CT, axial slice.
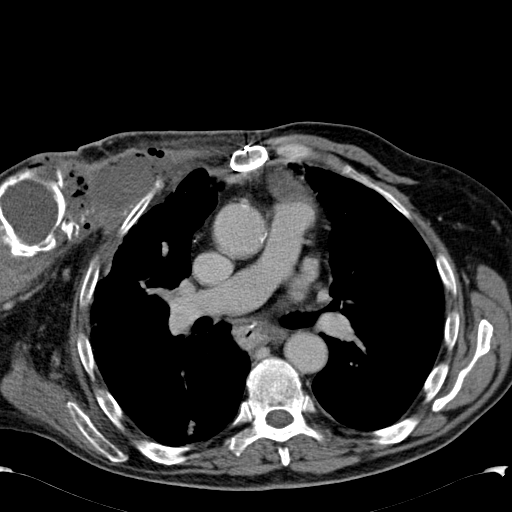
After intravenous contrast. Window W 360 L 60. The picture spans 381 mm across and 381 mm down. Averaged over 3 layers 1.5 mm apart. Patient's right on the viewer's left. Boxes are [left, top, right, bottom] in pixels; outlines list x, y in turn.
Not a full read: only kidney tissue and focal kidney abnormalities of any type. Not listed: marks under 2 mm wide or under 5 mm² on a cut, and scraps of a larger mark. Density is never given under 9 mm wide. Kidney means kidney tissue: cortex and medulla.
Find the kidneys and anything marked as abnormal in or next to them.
No kidney is on this slice, which lies about 15 cm above the level of the kidneys.